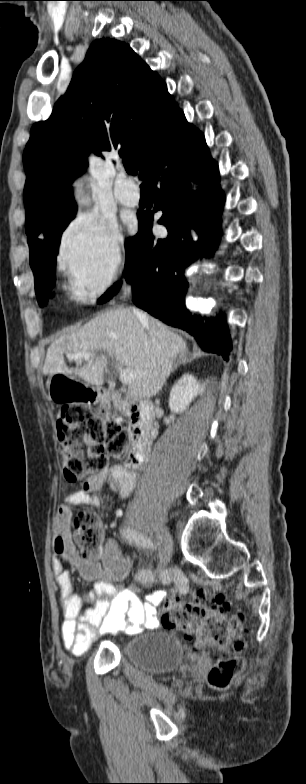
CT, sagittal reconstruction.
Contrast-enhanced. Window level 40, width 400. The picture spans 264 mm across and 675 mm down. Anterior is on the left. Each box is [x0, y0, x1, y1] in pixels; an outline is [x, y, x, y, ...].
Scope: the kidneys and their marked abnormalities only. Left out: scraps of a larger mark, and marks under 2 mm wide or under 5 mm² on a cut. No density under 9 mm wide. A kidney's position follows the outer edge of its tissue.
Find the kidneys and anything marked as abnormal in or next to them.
Right kidney [168, 372, 206, 413].
The right kidney has an abnormality of 18 by 16 mm, posterior part, at [202, 379, 223, 398]; attenuation near 20 HU, hypodense to the adjacent parenchyma (105 HU).